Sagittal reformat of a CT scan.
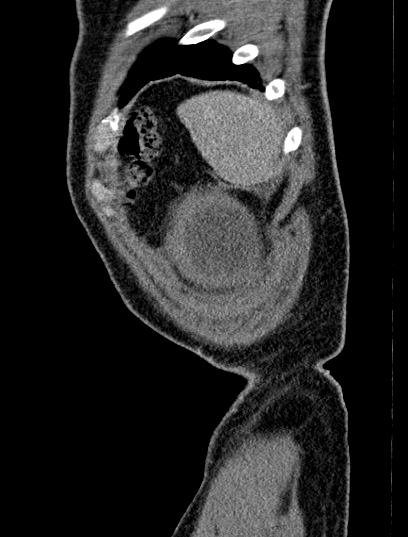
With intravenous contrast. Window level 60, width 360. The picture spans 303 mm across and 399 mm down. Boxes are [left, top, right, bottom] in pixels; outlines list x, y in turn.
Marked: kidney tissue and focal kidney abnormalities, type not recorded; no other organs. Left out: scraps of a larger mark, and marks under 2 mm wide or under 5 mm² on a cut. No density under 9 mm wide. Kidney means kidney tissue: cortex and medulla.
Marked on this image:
Left kidney [164, 230, 179, 258].
76 mm lesion of the left kidney, outline [198, 190, 217, 191, 225, 199, 238, 204, 242, 209, 246, 211, 254, 222, 255, 259, 254, 262, 249, 266, 248, 271, 237, 285, 202, 286, 191, 277, 187, 276, 180, 268, 178, 268, 175, 260, 172, 257, 177, 246, 177, 243, 168, 232, 172, 228, 174, 220, 177, 217, 181, 206]; average density 20 HU, close to the kidney tissue beside it (about 30 HU).